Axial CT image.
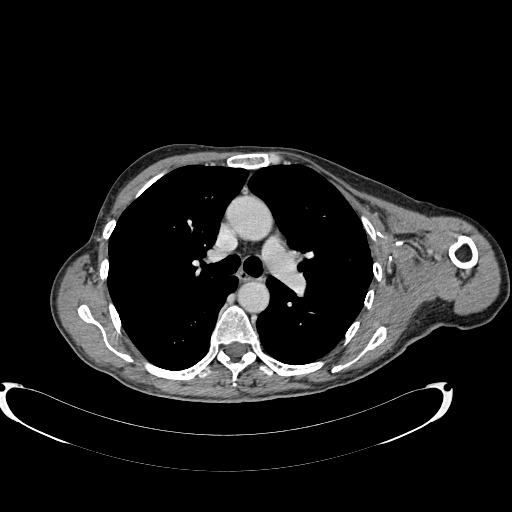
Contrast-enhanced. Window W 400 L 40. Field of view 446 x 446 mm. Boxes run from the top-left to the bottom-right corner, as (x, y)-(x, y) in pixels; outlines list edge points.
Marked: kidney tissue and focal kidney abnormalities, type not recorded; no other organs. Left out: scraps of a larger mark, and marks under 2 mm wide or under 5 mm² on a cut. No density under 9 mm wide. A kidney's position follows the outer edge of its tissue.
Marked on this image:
This slice is roughly 18 cm above the level of the kidneys and shows no kidney.